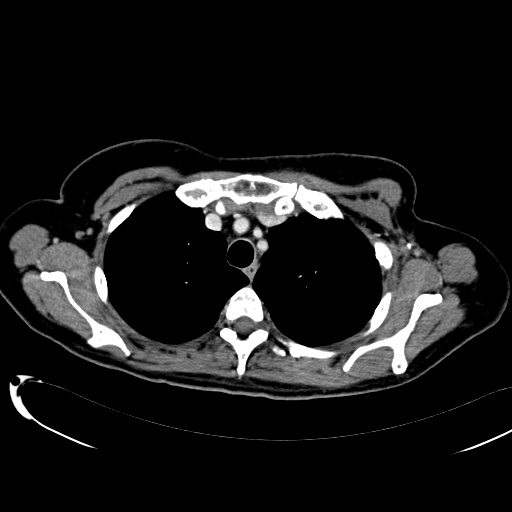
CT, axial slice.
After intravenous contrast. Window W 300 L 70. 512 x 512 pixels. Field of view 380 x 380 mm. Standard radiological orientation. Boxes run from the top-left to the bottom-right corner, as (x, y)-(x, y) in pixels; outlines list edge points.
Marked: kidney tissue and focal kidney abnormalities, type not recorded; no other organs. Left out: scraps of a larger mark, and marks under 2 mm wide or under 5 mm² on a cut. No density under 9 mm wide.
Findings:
No kidney is on this slice, which lies about 21 cm above the level of the kidneys.